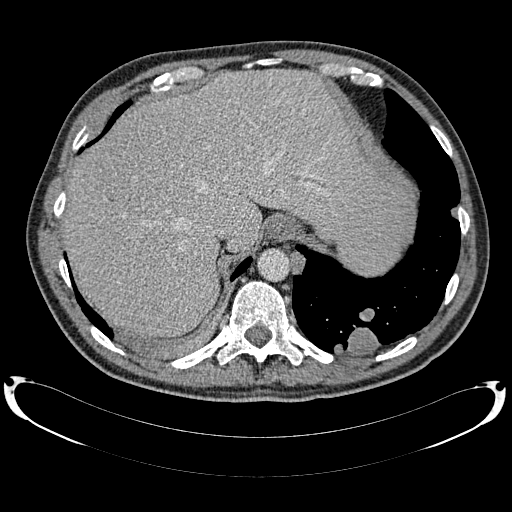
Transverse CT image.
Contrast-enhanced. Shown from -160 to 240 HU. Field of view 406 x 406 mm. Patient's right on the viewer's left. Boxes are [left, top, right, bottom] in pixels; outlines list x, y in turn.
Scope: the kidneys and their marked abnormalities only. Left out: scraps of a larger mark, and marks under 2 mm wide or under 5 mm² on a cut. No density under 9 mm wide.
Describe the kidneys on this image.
This slice is roughly 3 cm above the level of the kidneys and shows no kidney.